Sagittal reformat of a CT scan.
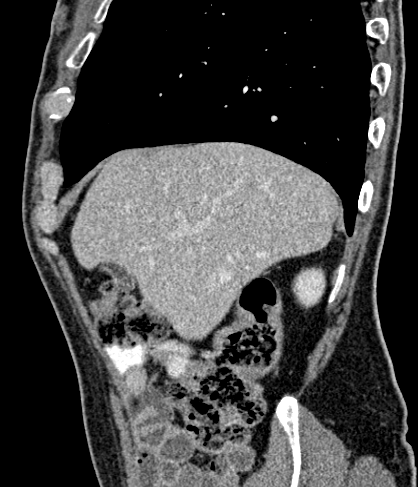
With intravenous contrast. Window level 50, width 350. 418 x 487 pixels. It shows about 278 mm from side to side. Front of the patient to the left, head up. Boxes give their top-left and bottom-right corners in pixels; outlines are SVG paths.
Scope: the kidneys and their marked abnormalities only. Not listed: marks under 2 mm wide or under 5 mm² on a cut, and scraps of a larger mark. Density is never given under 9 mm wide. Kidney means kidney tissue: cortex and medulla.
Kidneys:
The right renal parenchyma is at x1=293 y1=267 x2=327 y2=307.
The right kidney shows no marked lesion here.